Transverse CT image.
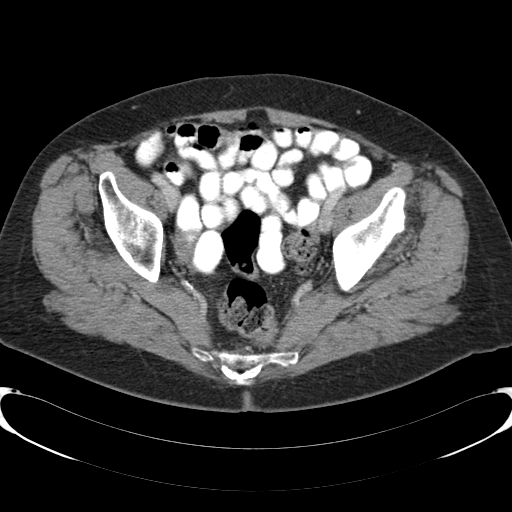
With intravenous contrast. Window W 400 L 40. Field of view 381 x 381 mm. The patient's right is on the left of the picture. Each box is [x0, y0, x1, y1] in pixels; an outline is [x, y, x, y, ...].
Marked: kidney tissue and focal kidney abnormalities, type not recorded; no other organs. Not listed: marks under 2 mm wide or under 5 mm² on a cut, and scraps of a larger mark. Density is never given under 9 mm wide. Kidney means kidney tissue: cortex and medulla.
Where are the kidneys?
This slice is about 9 cm below the level of the kidneys and shows no kidney.
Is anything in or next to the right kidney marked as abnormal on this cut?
No.
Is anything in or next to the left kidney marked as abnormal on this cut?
No.